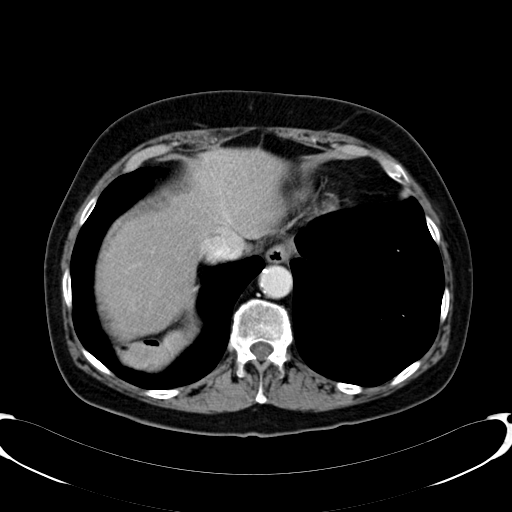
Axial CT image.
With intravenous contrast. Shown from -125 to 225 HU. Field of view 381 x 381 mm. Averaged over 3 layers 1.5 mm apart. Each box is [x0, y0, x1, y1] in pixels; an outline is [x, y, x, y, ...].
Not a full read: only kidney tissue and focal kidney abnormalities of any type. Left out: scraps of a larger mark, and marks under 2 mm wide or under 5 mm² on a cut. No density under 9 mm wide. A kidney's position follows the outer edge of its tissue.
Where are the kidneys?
The slice lies above the level of the kidney, by about 3 cm; no kidney tissue is cut.
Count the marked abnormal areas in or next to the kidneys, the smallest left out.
None.